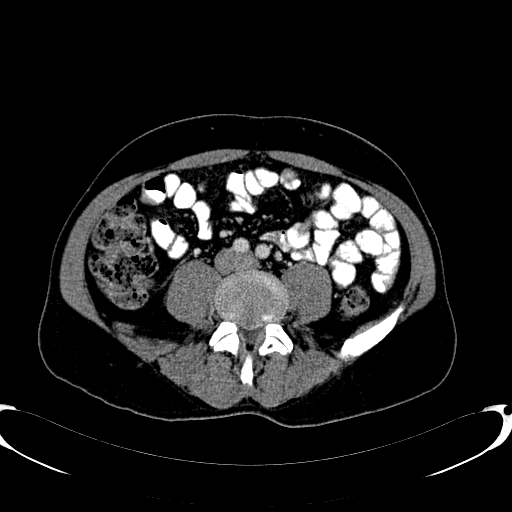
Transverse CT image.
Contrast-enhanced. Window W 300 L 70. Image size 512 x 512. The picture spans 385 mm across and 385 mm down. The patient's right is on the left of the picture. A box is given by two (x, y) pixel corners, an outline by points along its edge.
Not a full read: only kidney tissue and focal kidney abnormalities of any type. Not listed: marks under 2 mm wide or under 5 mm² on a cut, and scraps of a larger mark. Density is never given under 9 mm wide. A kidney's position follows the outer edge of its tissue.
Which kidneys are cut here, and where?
No kidney is on this slice, which lies less than 3 cm below the level of the kidneys.
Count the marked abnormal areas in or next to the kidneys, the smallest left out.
None.